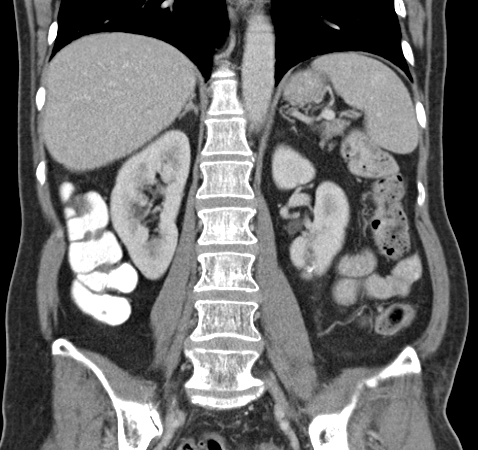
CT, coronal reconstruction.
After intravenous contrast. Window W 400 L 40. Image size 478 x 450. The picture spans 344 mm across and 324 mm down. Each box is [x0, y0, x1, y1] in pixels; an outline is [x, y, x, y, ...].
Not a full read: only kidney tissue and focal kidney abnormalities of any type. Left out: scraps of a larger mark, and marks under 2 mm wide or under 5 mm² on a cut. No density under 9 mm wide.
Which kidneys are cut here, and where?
Right kidney tissue: outline [171, 130, 181, 131, 185, 134, 189, 141, 191, 153, 190, 170, 182, 194, 181, 203, 177, 215, 176, 226, 178, 230, 178, 241, 174, 254, 164, 274, 158, 279, 148, 279, 134, 264, 114, 229, 110, 212, 110, 197, 117, 176, 124, 163, 159, 136]. Left kidney tissue: in two parts, outline [281, 146, 290, 147, 313, 164, 316, 172, 312, 180, 308, 183, 288, 190, 280, 189, 276, 185, 272, 178, 272, 160, 275, 150] and outline [324, 182, 335, 183, 341, 188, 345, 194, 350, 209, 349, 221, 345, 230, 343, 245, 334, 258, 329, 269, 321, 274, 313, 275, 310, 278, 306, 278, 303, 276, 304, 270, 295, 267, 293, 264, 290, 257, 289, 248, 292, 242, 297, 237, 307, 235, 310, 233, 313, 227, 316, 191, 318, 187].
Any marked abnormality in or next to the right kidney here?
None to list on this cut.
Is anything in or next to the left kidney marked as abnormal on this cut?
Yes. 0.7 x 0.6 cm lesion of the left kidney, lower third, at [304, 258, 314, 269].